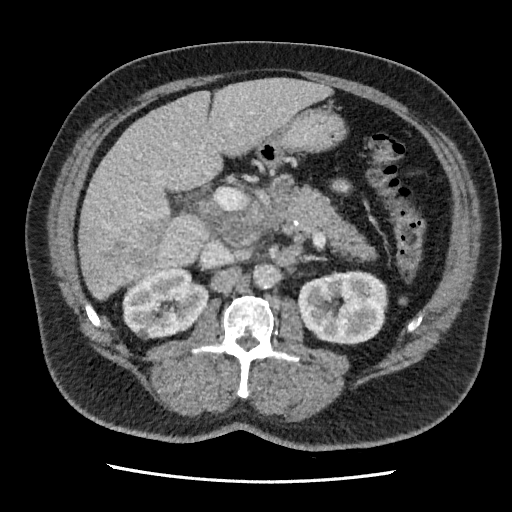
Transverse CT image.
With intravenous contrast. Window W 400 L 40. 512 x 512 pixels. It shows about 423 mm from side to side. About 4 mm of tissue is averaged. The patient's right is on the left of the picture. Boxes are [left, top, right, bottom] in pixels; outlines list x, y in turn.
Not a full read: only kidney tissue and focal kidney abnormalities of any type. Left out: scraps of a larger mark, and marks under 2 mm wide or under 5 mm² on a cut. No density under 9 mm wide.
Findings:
Right kidney tissue: outline [173, 268, 182, 269, 188, 272, 190, 274, 192, 283, 194, 285, 203, 287, 208, 292, 207, 305, 197, 320, 188, 329, 180, 331, 172, 336, 149, 338, 149, 334, 147, 333, 147, 330, 145, 328, 141, 329, 137, 333, 128, 326, 124, 317, 123, 307, 125, 296, 133, 286, 147, 276]. Left kidney tissue: [297, 270, 389, 346].
[{"finding": "focal abnormality", "kidney": "right", "site": "posterolateral part", "size": "1.0 x 0.9 cm", "location": "[136, 327, 150, 340]"}]
The left kidney shows no marked focal abnormality here.